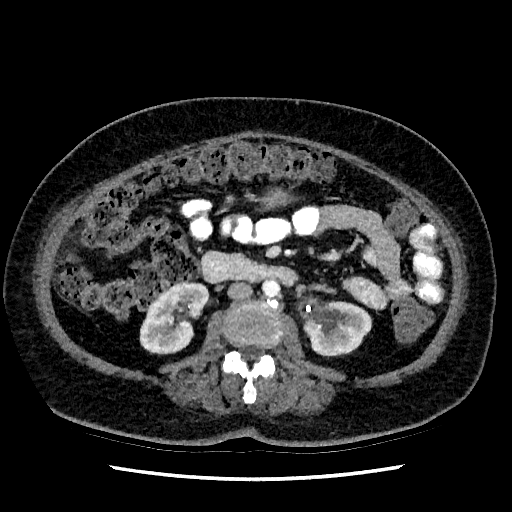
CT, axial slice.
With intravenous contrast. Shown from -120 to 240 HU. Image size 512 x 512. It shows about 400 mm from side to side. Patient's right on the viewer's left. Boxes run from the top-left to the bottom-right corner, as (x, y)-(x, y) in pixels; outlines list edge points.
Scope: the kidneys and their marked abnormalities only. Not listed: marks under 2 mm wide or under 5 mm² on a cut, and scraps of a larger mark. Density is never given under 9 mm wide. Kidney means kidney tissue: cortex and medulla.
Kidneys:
Right kidney (139, 281)-(211, 355). Left kidney tissue: (303, 300)-(374, 359).
No lesion is recorded in either kidney on this cut.